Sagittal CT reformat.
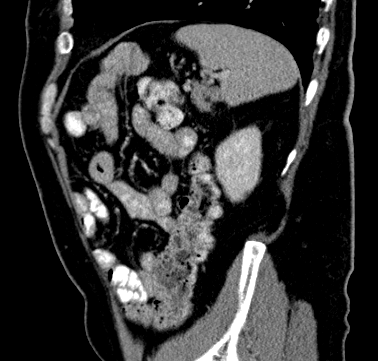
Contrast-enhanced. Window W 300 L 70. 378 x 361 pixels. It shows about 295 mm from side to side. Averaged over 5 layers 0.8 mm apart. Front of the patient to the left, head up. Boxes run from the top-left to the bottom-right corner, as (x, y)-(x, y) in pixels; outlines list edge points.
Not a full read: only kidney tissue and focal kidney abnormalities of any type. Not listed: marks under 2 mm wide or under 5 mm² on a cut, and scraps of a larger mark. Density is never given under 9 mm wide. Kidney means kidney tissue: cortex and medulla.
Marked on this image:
The left renal parenchyma is at (214, 127)-(265, 202).
No abnormality is recorded in the left kidney on this cut.